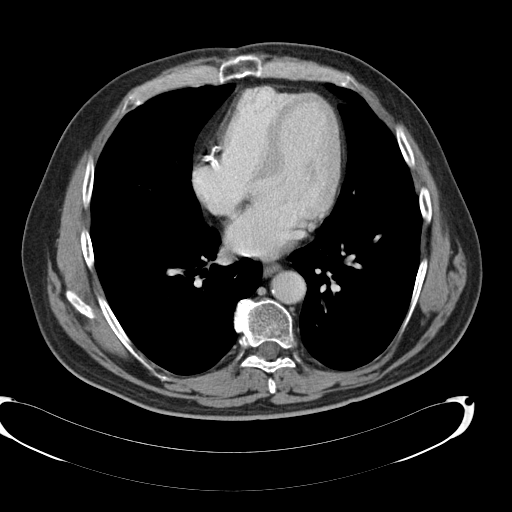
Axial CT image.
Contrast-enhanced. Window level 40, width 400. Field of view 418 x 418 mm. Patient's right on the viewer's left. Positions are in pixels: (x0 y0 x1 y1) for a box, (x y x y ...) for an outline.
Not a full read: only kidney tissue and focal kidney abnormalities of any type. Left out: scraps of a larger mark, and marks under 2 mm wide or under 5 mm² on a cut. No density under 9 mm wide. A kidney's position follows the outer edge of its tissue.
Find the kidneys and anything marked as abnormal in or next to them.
No kidney is on this slice, which lies roughly 11 cm above the level of the kidneys.